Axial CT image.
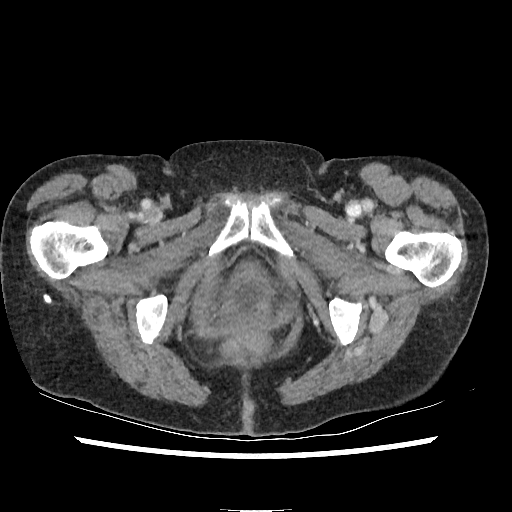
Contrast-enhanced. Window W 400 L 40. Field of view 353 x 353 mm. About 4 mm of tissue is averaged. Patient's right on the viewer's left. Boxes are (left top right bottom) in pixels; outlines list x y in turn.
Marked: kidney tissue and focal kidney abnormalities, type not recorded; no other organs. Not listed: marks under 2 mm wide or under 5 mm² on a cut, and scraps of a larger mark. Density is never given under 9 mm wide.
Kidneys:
No kidney is on this slice, which lies about 18 cm below the level of the kidneys.